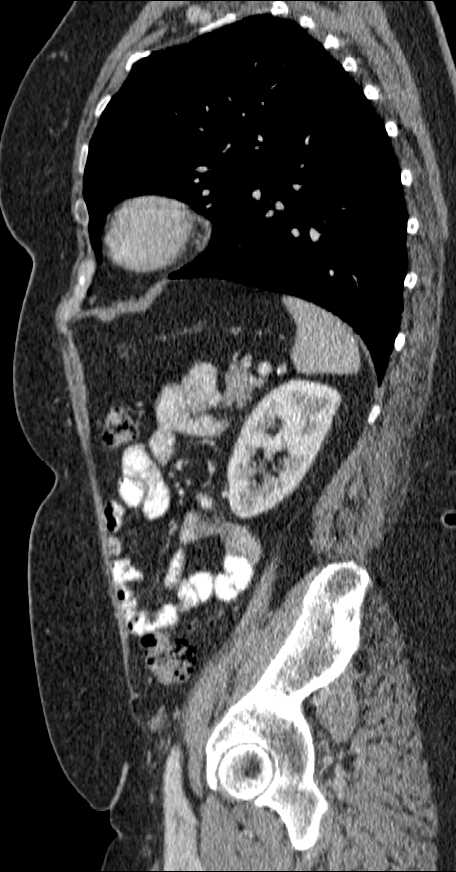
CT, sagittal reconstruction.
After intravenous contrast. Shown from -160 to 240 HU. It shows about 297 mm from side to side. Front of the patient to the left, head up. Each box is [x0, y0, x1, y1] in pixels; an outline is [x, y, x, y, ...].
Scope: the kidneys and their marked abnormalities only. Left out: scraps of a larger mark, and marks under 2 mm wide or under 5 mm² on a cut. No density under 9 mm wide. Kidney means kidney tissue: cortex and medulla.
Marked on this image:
Left kidney tissue: [225, 376, 343, 521].
No focal abnormality is marked in the left kidney on this image.